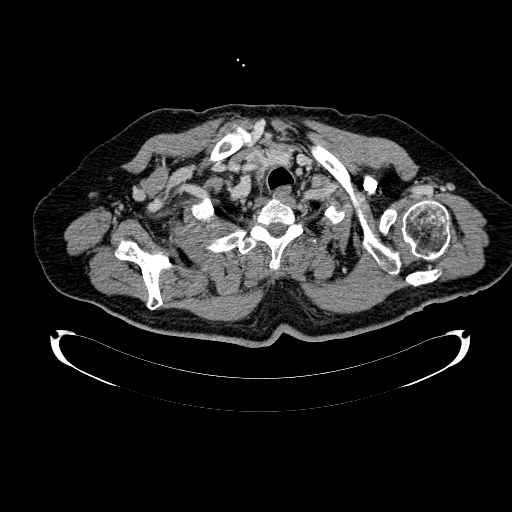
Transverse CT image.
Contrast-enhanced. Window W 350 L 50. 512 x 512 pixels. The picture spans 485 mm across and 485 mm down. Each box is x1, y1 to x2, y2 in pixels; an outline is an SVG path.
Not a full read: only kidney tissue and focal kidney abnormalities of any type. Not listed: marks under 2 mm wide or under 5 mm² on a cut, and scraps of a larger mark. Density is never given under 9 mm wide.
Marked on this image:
This slice is roughly 26 cm above the level of the kidneys and shows no kidney.